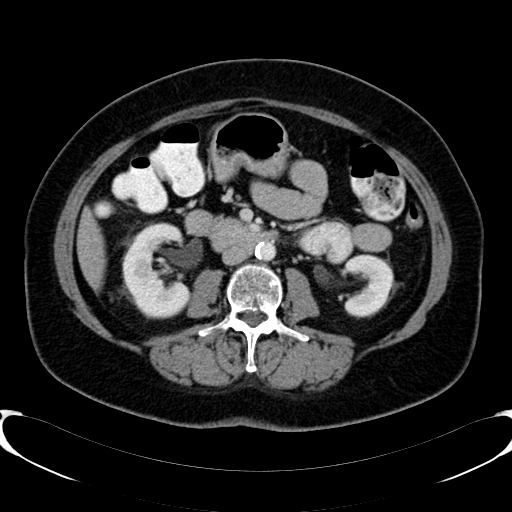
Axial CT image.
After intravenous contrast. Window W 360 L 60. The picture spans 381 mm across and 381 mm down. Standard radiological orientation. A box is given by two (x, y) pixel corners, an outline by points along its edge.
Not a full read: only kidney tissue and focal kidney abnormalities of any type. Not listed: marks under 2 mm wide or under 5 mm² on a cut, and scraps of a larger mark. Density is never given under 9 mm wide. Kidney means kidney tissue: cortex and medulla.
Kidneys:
Right kidney tissue: (121, 222)-(190, 320). Left kidney tissue: (343, 253)-(394, 319).
No focal lesion is recorded in either kidney on this cut.